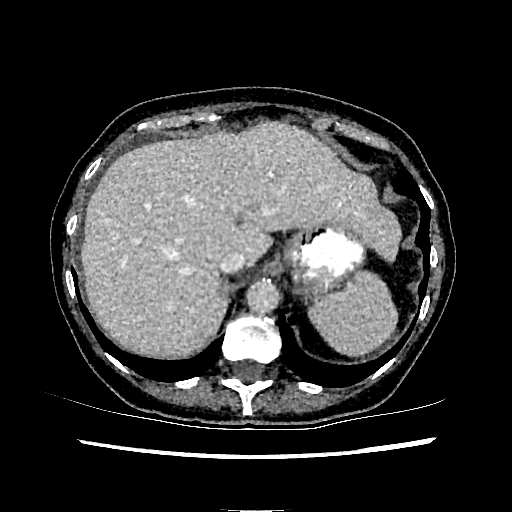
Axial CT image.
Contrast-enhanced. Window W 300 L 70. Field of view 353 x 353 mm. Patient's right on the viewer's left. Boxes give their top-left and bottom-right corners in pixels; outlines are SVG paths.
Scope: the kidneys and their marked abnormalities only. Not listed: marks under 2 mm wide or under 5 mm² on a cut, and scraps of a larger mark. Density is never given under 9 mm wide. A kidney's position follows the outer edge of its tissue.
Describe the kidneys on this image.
No kidney is on this slice, which lies less than 3 cm above the level of the kidneys.